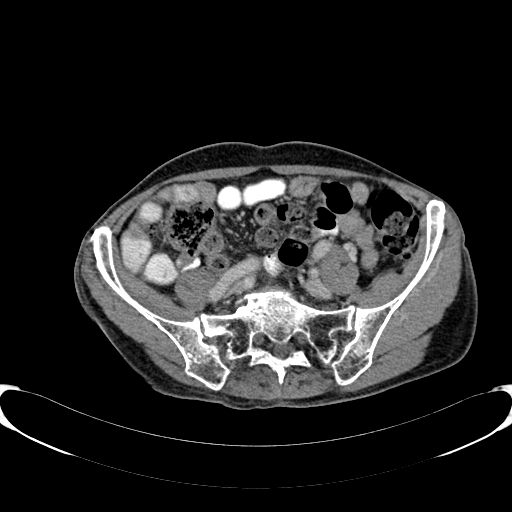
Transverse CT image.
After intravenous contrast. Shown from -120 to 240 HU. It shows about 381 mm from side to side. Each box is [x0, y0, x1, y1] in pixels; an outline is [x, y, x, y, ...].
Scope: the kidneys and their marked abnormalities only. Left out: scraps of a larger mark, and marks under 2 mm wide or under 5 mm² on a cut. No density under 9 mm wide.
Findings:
No kidney is on this slice, which lies roughly 4 cm below the level of the kidneys.